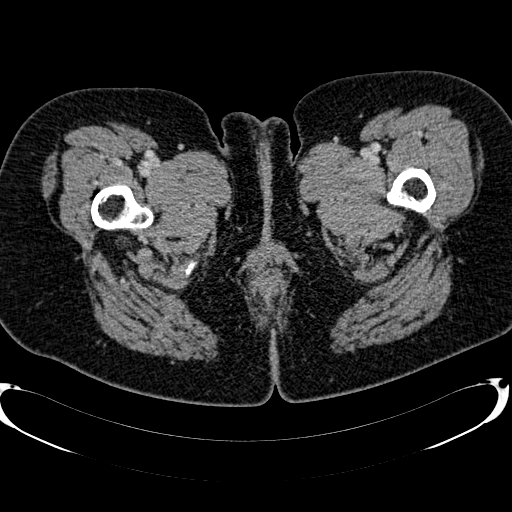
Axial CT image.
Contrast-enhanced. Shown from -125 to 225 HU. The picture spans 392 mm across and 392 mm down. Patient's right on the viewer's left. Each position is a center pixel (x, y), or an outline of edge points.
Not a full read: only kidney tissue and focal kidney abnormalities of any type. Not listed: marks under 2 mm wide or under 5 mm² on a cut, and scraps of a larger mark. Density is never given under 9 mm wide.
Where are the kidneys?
No kidney is on this slice, which lies roughly 23 cm below the level of the kidneys.
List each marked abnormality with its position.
None.